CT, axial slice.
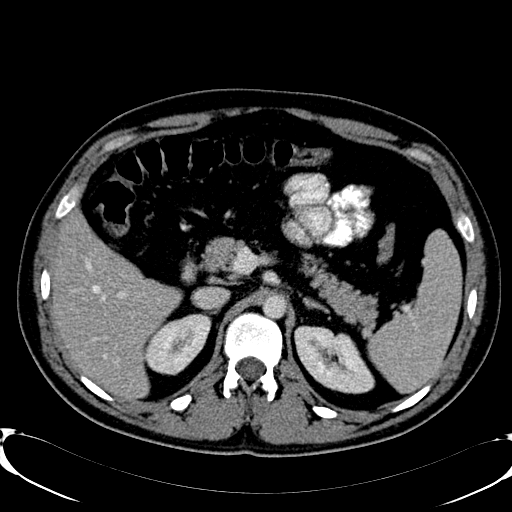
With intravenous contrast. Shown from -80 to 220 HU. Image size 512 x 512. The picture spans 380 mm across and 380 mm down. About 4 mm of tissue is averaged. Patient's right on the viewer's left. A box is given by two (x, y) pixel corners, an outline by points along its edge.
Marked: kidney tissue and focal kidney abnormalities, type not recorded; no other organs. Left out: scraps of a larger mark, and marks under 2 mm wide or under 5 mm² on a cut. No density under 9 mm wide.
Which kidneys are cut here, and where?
Right kidney tissue: (144, 313)-(213, 376), cut through its upper pole. Left kidney tissue: (293, 325)-(375, 396).
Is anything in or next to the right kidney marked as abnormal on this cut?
No. No focal abnormality is marked in the right kidney on this image.
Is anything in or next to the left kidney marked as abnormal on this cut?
None to list on this cut.